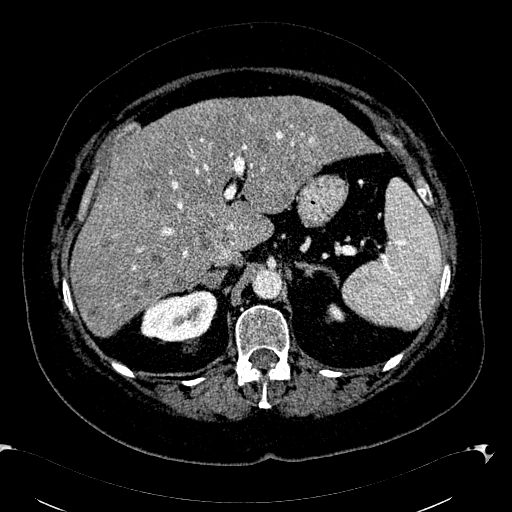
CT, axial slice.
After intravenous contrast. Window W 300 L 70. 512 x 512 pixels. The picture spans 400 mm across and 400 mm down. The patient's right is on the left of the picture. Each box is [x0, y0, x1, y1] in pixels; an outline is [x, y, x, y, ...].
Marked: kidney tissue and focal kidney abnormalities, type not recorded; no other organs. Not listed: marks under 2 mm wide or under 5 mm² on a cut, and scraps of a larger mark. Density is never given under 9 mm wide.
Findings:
Right kidney tissue: outline [198, 292, 210, 293, 216, 299, 217, 303, 215, 315, 212, 318, 211, 324, 206, 332, 199, 335, 196, 338, 177, 342, 162, 341, 164, 340, 157, 339, 154, 337, 148, 337, 143, 333, 143, 323, 145, 322, 145, 316, 150, 308, 159, 305, 160, 303, 165, 301, 173, 300, 174, 298, 187, 297, 191, 294]; the slice crosses its upper pole. Left kidney [328, 305, 344, 321].
No focal abnormality is recorded in either kidney on this cut.